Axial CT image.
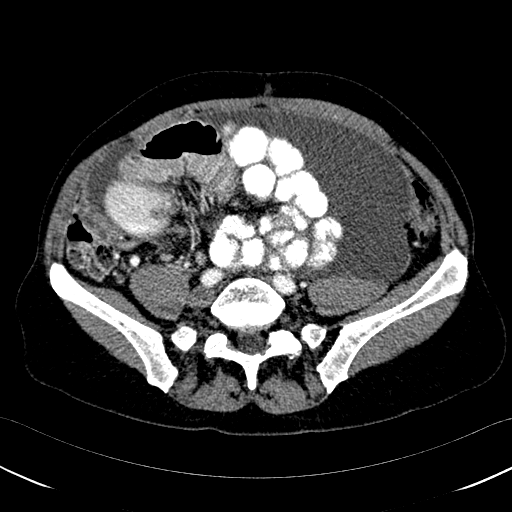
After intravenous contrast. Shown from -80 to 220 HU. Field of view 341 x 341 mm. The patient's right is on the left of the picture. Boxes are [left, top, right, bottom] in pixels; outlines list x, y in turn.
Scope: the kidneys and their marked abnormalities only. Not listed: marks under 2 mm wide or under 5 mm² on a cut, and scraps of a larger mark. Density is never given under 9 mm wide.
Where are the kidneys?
No kidney is on this slice, which lies roughly 7 cm below the level of the kidneys.
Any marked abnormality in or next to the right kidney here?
No.
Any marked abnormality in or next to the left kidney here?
No.